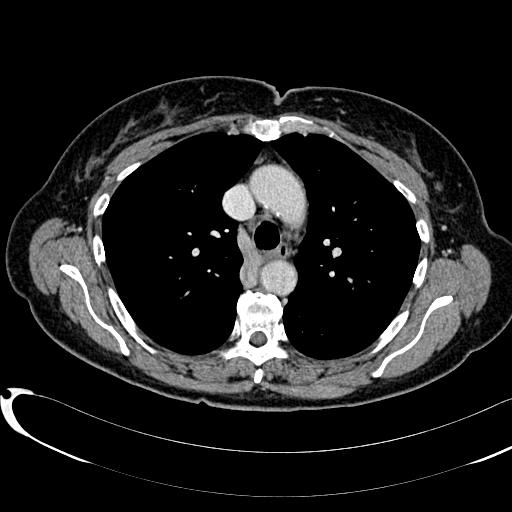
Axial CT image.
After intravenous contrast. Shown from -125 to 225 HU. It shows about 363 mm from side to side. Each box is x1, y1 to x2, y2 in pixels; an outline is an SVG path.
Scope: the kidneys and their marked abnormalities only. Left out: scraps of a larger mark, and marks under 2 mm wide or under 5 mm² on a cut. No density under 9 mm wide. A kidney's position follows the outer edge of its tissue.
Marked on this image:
No kidney is on this slice, which lies roughly 18 cm above the level of the kidneys.